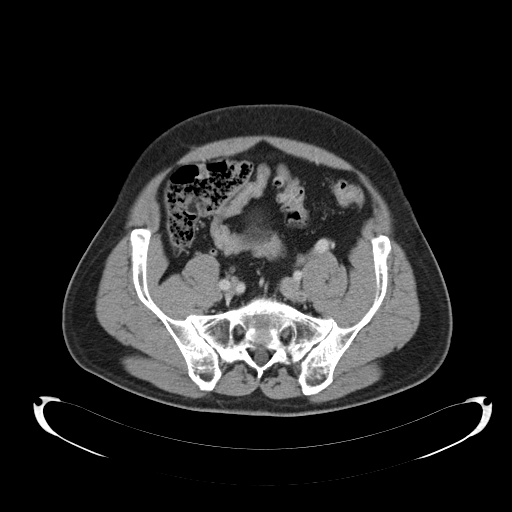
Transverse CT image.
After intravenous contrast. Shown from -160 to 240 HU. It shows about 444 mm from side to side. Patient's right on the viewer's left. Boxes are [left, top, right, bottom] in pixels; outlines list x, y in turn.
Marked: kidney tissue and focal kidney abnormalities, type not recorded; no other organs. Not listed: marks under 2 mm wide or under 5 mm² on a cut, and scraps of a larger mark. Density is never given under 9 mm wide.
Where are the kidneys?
The slice lies below the level of the kidneys, by roughly 7 cm; no kidney tissue is cut.
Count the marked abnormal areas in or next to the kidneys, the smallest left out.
None.